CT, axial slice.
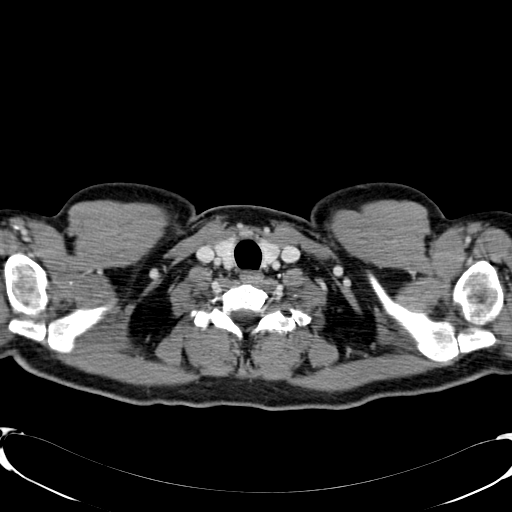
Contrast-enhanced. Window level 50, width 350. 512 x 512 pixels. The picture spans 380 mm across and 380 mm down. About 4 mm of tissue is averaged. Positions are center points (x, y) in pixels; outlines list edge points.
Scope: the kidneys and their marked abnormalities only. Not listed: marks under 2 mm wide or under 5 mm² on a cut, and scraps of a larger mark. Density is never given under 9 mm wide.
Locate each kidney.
The slice lies above the level of the kidneys, by about 27 cm; no kidney tissue is cut.
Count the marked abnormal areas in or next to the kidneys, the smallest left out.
None.